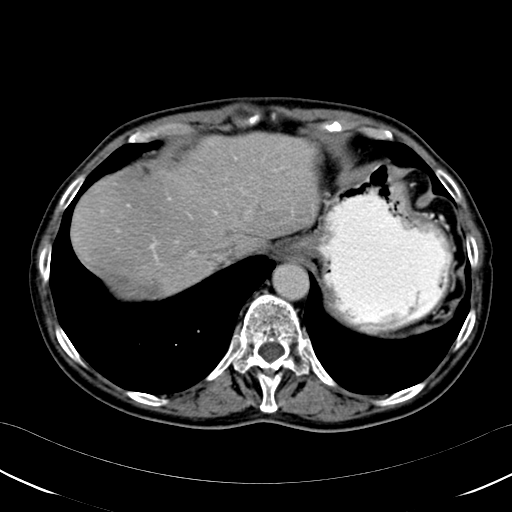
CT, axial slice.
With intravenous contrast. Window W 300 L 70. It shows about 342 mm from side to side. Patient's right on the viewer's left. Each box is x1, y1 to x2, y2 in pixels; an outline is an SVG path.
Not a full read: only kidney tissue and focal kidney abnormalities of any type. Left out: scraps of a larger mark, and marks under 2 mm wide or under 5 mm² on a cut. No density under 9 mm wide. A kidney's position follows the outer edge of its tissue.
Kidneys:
This slice is roughly 4 cm above the level of the kidneys and shows no kidney.